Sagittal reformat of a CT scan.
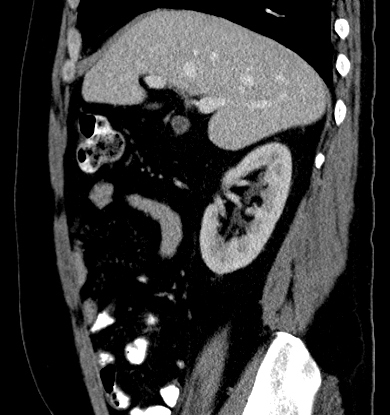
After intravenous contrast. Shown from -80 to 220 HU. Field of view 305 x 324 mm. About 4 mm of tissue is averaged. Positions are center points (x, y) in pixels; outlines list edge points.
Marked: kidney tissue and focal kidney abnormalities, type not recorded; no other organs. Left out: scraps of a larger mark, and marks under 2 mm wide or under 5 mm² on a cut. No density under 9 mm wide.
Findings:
Right kidney tissue: outline (272, 142) (278, 142) (284, 145) (290, 152) (292, 161) (291, 186) (286, 201) (284, 203) (282, 213) (274, 225) (274, 229) (259, 255) (246, 267) (219, 276) (208, 268) (201, 255) (200, 231) (205, 211) (209, 205) (215, 203) (218, 205) (218, 232) (226, 242) (231, 240) (233, 237) (240, 236) (246, 231) (250, 222) (254, 218) (256, 209) (263, 202) (264, 191) (268, 186) (265, 182) (265, 169) (256, 169) (230, 185) (227, 185) (223, 181) (223, 178) (230, 169) (234, 168) (250, 152) (262, 145).
No lesion is recorded in the right kidney on this cut.